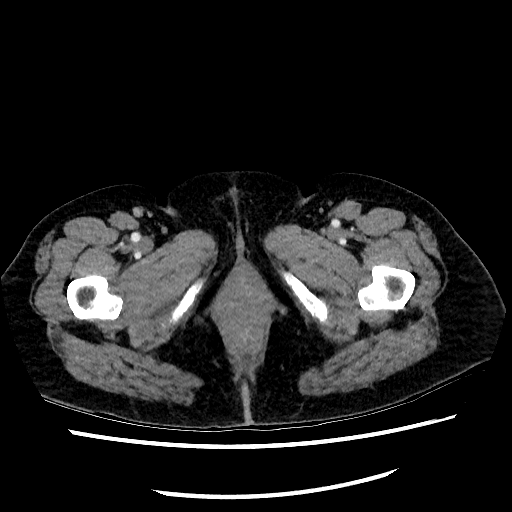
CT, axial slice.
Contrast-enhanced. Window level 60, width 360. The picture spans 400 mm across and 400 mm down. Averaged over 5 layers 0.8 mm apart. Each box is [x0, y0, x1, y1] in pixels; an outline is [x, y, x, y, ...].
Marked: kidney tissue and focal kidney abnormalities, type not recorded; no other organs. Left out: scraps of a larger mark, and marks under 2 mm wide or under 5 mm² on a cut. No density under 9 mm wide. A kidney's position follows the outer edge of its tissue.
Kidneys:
The slice lies below the level of the kidneys, by about 20 cm; no kidney tissue is cut.